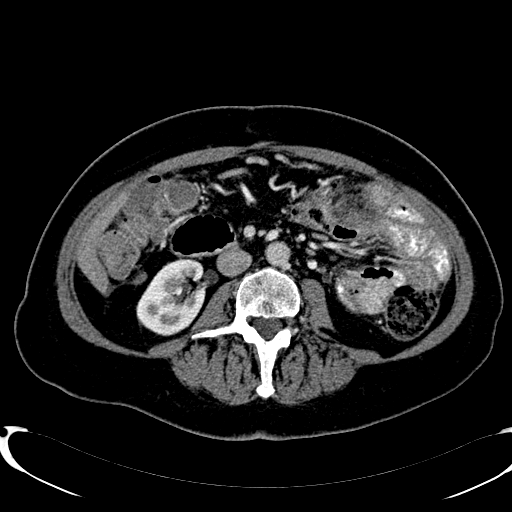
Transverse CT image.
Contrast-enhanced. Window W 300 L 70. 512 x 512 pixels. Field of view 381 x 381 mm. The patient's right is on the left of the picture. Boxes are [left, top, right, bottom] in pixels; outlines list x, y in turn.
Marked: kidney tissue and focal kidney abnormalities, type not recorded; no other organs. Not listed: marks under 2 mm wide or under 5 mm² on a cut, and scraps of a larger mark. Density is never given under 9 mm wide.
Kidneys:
Right kidney tissue: outline [187, 259, 195, 260, 202, 265, 203, 277, 199, 281, 194, 281, 191, 278, 184, 286, 181, 291, 180, 300, 182, 302, 185, 298, 190, 296, 198, 288, 200, 284, 204, 284, 206, 285, 206, 293, 202, 308, 200, 309, 199, 313, 196, 315, 196, 317, 188, 327, 182, 329, 175, 335, 159, 335, 158, 333, 153, 332, 151, 329, 144, 327, 138, 320, 138, 302, 144, 295, 145, 290, 151, 284, 153, 278, 163, 267, 172, 262]. The left kidney is not seen on this cut.
The right kidney shows no marked focal lesion here.